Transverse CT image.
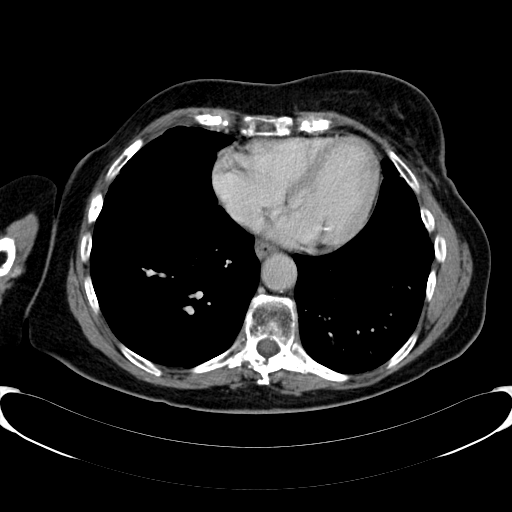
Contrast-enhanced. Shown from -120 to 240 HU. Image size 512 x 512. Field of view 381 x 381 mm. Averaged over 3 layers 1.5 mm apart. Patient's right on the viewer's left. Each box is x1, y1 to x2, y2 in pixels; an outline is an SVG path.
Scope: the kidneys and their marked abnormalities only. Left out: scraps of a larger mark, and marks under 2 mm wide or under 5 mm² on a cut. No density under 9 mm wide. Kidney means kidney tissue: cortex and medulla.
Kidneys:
This slice is about 4 cm above the level of the kidneys and shows no kidney.